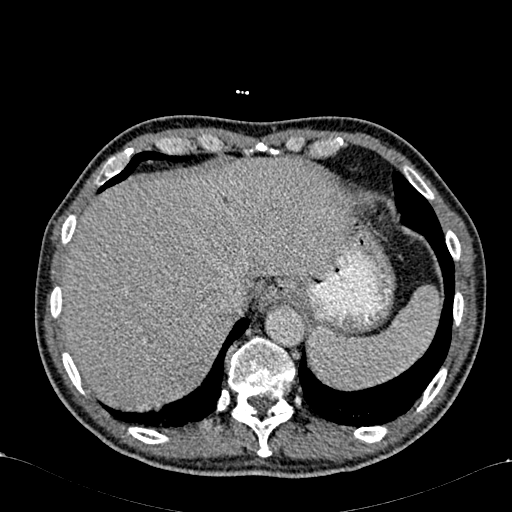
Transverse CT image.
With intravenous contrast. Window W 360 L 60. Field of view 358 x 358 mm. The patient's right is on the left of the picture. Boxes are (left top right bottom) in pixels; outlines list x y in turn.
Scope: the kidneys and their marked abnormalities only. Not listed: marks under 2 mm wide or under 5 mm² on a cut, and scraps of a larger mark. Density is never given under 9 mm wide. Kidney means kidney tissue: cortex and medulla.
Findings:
The slice lies above the level of the kidney, by about 4 cm; no kidney tissue is cut.